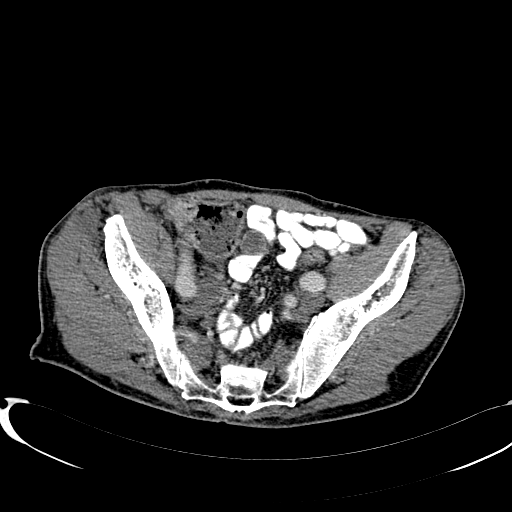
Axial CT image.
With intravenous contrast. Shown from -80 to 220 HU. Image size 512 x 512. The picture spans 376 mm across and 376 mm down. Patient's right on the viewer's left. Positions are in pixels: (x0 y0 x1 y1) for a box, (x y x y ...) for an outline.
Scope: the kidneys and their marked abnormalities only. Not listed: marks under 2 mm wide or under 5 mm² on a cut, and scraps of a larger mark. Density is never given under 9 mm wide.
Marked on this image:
This slice is about 12 cm below the level of the kidneys and shows no kidney.